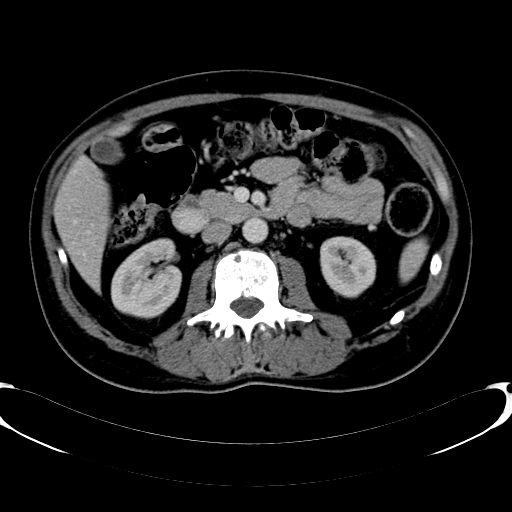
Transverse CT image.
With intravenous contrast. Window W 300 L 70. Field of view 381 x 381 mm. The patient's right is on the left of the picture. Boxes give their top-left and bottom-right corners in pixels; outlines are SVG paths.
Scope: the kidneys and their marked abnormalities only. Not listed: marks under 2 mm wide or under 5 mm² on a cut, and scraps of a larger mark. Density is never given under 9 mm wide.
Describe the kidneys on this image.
Right kidney tissue: outline M159 239H168L169 241L173 242V244L175 245V258L153 261L149 264L146 273L148 274L149 279L151 280L164 267L173 266L180 270V272L182 273V283L181 289L179 290V293L177 294L175 301L159 316L152 318H140L132 316L131 314L122 313L120 310L116 308L111 299V280L114 274L116 273L121 263L134 251L139 249L146 243L158 241Z, cut through its interpolar region. Left kidney tissue: outline M336 237H350L356 239L357 241L363 243L374 254L377 267L374 284L366 292L362 293L359 297L348 298L336 293L327 284L323 272L321 271V245L328 239Z, cut through its lower pole.
No focal abnormality is marked in either kidney on this image.